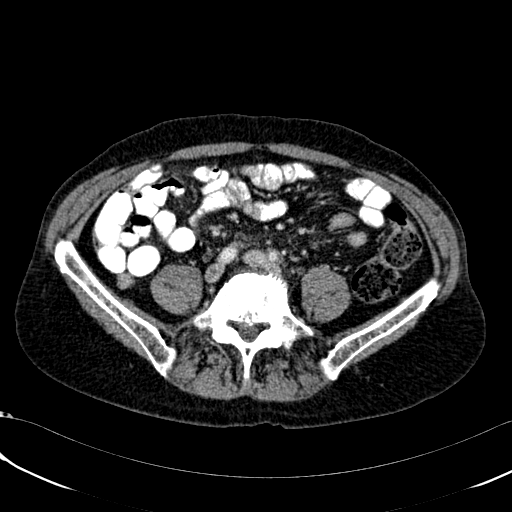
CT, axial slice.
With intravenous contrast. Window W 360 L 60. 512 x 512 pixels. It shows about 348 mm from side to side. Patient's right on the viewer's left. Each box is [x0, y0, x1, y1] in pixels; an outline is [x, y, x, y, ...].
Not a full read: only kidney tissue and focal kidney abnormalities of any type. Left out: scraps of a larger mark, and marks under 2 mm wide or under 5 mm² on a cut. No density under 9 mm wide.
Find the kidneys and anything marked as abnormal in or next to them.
The slice lies below the level of the kidneys, by roughly 3 cm; no kidney tissue is cut.